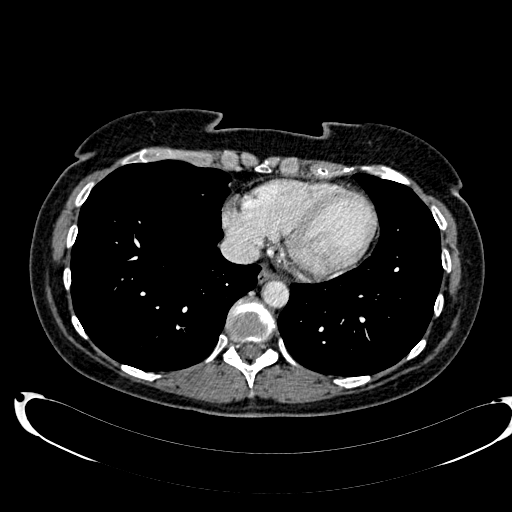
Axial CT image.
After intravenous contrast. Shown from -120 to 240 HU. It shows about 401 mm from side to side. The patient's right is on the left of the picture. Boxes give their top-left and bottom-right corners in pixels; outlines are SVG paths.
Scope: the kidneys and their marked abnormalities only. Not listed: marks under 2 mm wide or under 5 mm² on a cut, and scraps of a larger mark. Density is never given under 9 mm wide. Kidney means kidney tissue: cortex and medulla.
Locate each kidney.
This slice is about 7 cm above the level of the kidneys and shows no kidney.
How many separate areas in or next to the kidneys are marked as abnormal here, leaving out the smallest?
None.